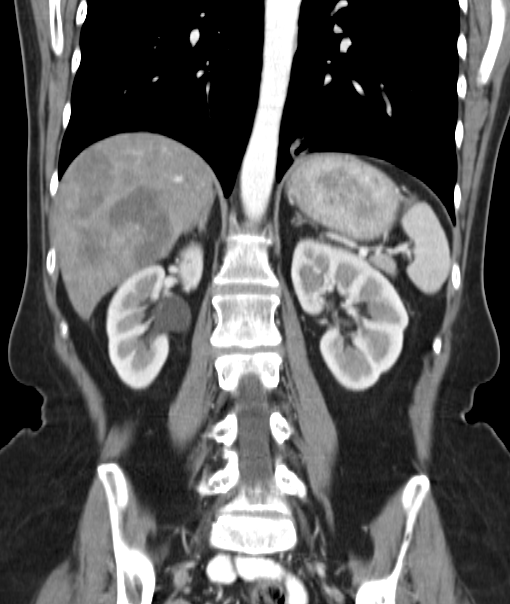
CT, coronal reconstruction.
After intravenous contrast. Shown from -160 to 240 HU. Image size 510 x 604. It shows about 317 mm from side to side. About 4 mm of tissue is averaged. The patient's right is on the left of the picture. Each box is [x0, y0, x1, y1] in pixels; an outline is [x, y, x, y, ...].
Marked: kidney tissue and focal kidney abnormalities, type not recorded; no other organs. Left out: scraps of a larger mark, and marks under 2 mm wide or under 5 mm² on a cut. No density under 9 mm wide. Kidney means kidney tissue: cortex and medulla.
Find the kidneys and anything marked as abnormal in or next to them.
Right kidney tissue: in two parts, outline [150, 267, 160, 267, 165, 271, 165, 274, 163, 284, 160, 290, 153, 299, 146, 301, 142, 305, 144, 326, 139, 335, 139, 339, 144, 344, 147, 345, 156, 336, 161, 333, 165, 333, 168, 336, 168, 353, 167, 359, 159, 374, 146, 387, 133, 388, 121, 380, 110, 359, 108, 347, 109, 338, 107, 333, 107, 312, 114, 294, 121, 287, 121, 285, 140, 271] and outline [192, 245, 199, 245, 202, 249, 203, 273, 201, 276, 200, 283, 193, 288, 187, 288, 182, 284, 182, 282, 179, 278, 180, 258, 183, 250]. The left renal parenchyma is at [289, 237, 410, 392].
No lesion is recorded in either kidney on this cut.